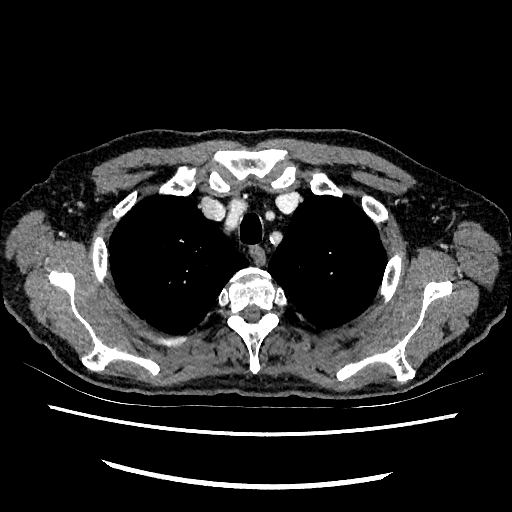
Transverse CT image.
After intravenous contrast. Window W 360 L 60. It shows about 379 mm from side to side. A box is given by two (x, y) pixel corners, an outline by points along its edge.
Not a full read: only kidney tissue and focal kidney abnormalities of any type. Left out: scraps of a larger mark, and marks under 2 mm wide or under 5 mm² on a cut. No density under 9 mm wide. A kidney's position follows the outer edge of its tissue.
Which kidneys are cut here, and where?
This slice is about 24 cm above the level of the kidneys and shows no kidney.
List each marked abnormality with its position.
None.